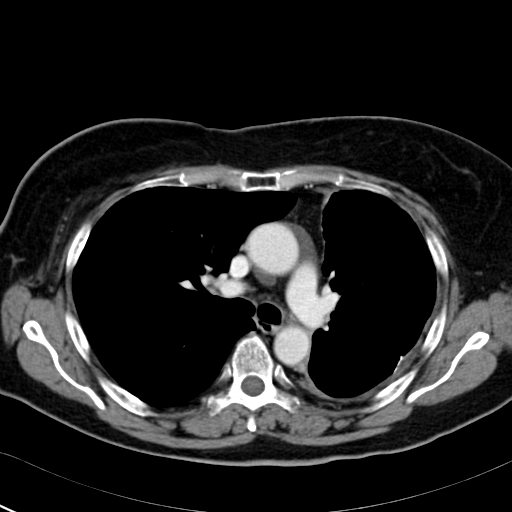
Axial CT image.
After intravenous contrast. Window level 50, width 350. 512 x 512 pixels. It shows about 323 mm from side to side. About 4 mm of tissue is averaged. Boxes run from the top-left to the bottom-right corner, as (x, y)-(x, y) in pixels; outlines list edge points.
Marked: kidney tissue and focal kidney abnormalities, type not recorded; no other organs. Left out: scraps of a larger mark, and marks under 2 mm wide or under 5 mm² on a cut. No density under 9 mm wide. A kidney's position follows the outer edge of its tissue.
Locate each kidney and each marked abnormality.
No kidney is on this slice, which lies about 17 cm above the level of the kidneys.